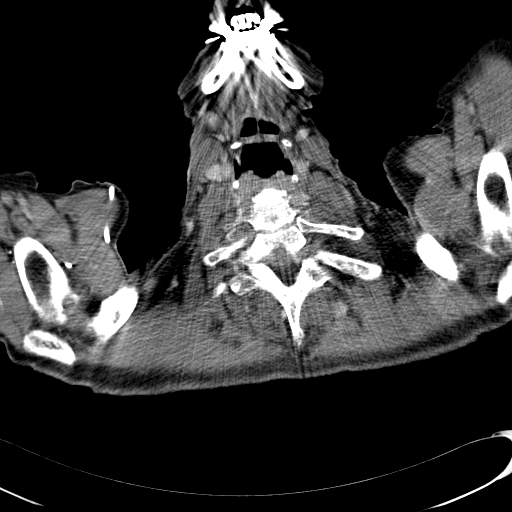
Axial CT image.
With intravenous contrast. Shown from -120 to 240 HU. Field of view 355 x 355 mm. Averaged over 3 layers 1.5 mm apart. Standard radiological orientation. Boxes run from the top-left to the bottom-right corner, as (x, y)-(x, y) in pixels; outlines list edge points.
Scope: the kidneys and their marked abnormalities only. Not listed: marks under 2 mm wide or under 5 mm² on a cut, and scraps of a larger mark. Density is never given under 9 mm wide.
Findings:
The slice lies above the level of the kidneys, by about 27 cm; no kidney tissue is cut.